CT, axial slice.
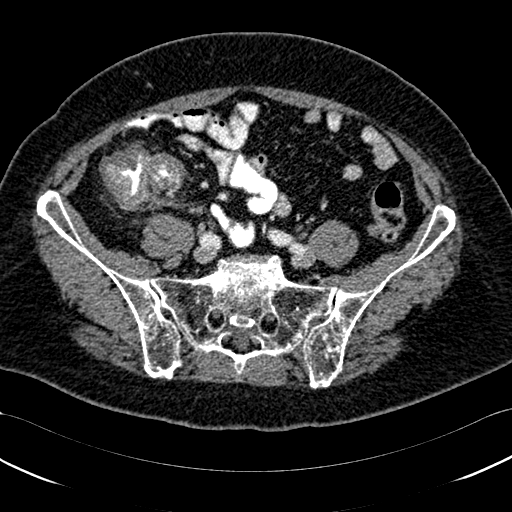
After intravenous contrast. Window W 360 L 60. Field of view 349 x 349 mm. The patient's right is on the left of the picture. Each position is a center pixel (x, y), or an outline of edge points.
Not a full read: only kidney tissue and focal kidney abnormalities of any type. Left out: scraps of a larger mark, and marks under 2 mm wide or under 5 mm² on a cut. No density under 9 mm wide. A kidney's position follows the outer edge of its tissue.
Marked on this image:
No kidney is on this slice, which lies about 6 cm below the level of the kidneys.